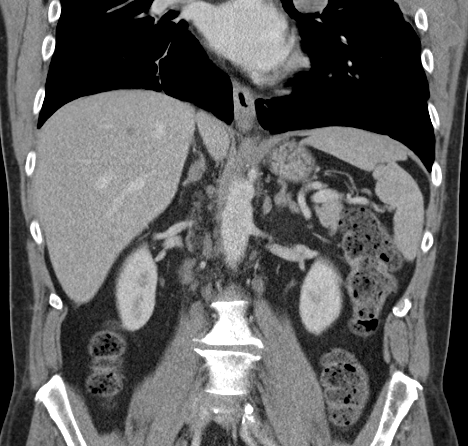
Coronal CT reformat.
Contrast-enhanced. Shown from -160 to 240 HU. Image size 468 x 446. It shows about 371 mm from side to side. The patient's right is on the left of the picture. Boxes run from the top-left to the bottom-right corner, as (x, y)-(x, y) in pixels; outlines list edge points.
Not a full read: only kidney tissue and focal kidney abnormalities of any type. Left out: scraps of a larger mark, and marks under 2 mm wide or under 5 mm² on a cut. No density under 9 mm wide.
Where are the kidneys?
Right kidney tissue: outline (145, 245) (146, 249) (153, 256) (157, 265) (158, 281) (155, 291) (155, 305) (146, 323) (138, 330) (128, 331) (124, 329) (120, 321) (117, 311) (117, 296) (115, 289) (122, 281) (120, 279) (120, 274) (123, 269) (123, 266) (131, 255) (135, 253) (139, 249) (139, 247). Left kidney tissue: outline (321, 257) (330, 261) (330, 263) (334, 266) (340, 277) (339, 286) (343, 293) (341, 299) (342, 309) (335, 320) (327, 329) (319, 334) (315, 334) (308, 330) (299, 312) (299, 298) (301, 285) (308, 271) (313, 262).
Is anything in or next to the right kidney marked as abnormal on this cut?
No. No focal abnormality is marked in the right kidney on this image.
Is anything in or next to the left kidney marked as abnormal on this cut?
No. No focal lesion is recorded in the left kidney on this cut.